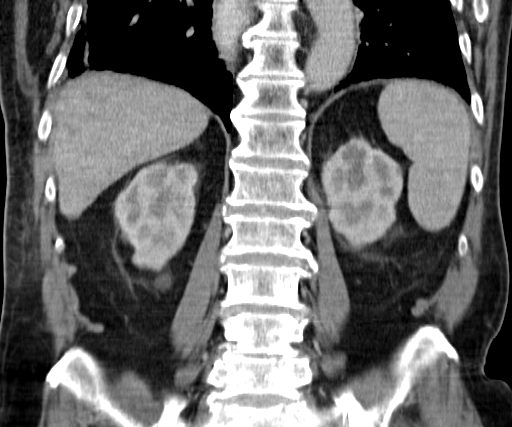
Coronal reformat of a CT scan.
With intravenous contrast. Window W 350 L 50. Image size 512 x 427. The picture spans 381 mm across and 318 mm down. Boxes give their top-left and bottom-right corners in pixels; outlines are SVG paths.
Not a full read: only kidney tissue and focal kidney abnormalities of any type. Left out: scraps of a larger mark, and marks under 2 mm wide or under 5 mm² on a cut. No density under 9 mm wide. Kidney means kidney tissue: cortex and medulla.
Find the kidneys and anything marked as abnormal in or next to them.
Right kidney x1=113 y1=159 x2=200 y2=272. Left kidney tissue: x1=319 y1=135 x2=405 y2=248.
Abnormality of the right kidney, lower pole, 12 mm, at x1=155 y1=272 x2=172 y2=289; mean about 15 HU, close to water in density, darker than the nearby kidney tissue (about 90 HU). Abnormality of the left kidney, at x1=325 y1=205 x2=332 y2=211; smaller than 5 mm in this plane.